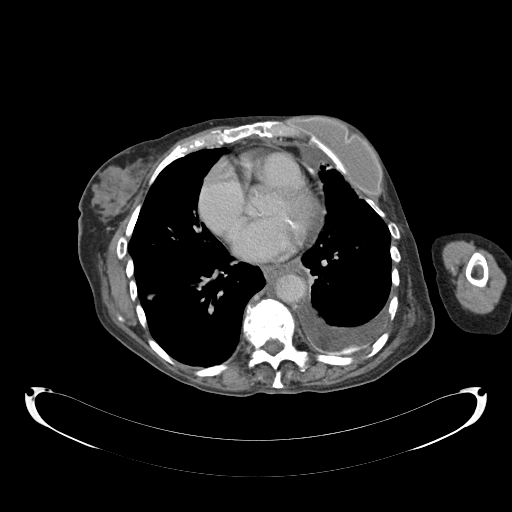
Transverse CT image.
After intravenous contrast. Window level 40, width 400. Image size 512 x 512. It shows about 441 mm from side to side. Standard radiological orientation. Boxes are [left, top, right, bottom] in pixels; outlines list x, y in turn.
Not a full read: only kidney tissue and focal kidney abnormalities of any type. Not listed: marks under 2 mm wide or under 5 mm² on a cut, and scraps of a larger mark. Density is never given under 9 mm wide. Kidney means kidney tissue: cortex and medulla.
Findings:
The slice lies above the level of the kidneys, by roughly 7 cm; no kidney tissue is cut.